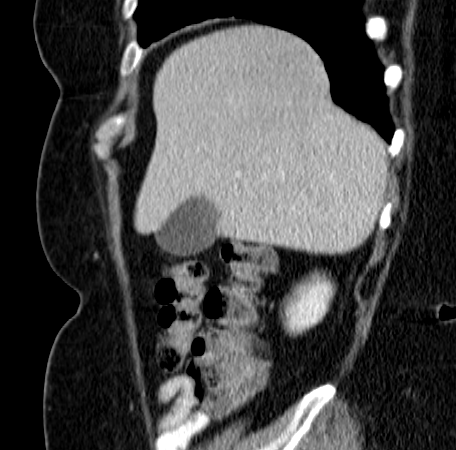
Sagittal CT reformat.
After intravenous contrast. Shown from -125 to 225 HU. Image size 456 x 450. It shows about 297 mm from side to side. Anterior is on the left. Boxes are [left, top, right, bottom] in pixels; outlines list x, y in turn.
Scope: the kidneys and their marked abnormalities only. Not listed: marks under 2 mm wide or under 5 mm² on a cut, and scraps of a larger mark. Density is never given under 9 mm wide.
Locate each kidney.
Right kidney tissue: outline [314, 278, 324, 278, 330, 283, 332, 287, 332, 295, 327, 307, 327, 311, 317, 324, 308, 329, 297, 333, 294, 331, 290, 331, 287, 329, 286, 318, 284, 315, 286, 307, 294, 296, 295, 291, 300, 286, 305, 283, 309, 283].
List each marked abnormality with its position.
No focal abnormality is marked in the right kidney on this image.